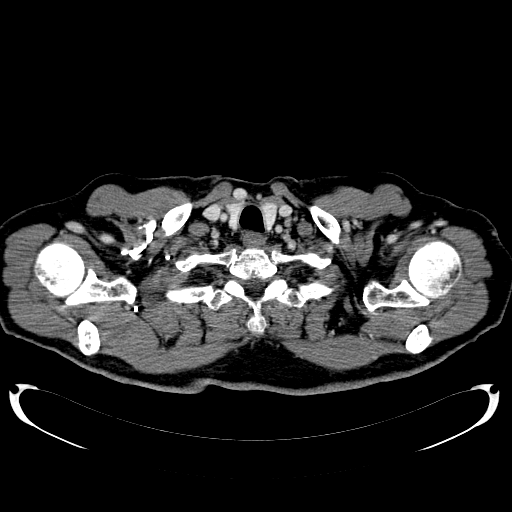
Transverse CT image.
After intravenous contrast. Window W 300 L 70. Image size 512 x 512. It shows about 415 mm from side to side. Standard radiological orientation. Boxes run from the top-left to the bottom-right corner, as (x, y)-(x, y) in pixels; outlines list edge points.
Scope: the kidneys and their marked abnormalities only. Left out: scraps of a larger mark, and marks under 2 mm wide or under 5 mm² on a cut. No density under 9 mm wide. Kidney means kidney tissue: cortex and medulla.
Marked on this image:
This slice is about 24 cm above the level of the kidneys and shows no kidney.